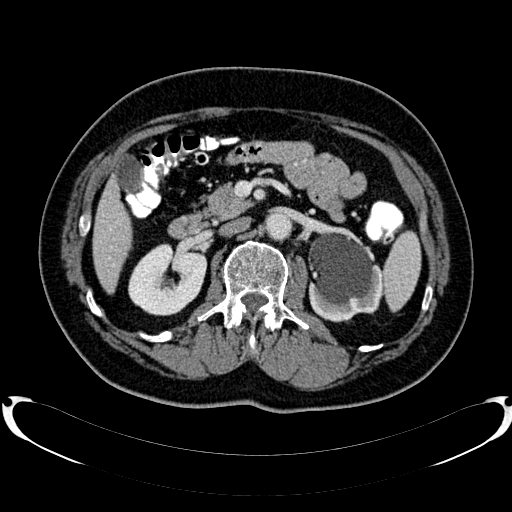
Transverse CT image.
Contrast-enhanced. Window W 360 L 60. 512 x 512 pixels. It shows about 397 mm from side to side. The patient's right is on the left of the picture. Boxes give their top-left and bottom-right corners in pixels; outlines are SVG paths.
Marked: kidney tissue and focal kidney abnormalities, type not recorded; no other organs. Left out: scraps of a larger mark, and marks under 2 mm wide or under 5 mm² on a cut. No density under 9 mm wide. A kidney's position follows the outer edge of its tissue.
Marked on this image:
Right kidney x1=127 y1=243 x2=209 y2=318. Left kidney x1=307 y1=264 x2=384 y2=323, cut through its middle third.
No abnormality is recorded in either kidney on this cut.